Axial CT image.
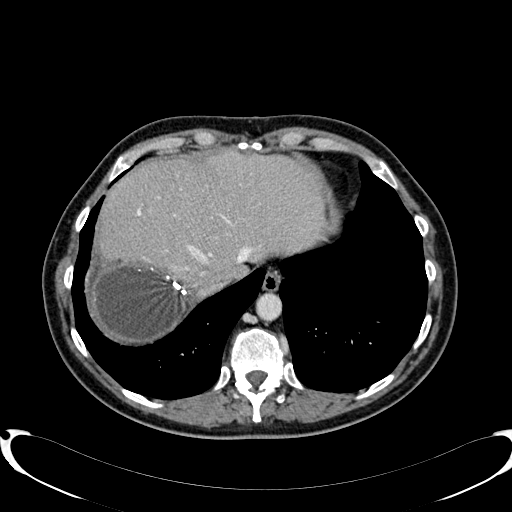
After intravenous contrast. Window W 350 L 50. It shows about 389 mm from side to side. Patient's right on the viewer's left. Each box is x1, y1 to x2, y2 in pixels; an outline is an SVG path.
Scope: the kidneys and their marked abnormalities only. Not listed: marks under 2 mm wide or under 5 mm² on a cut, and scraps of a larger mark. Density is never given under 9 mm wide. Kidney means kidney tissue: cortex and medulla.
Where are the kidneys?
No kidney is on this slice, which lies roughly 4 cm above the level of the kidneys.
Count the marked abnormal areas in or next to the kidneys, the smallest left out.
None.